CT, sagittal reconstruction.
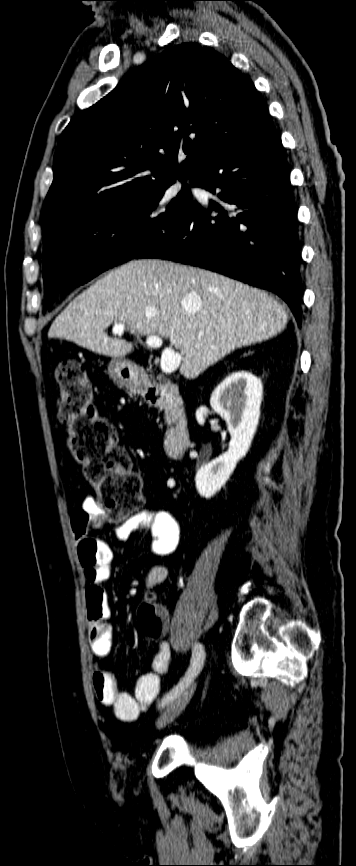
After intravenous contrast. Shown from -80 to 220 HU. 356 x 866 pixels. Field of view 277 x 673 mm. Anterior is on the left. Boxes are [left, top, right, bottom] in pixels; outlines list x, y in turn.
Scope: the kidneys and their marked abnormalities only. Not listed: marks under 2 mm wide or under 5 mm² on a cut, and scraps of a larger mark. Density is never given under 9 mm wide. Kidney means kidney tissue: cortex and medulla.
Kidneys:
Right kidney [193, 368, 265, 500].
No focal abnormality is marked in the right kidney on this image.